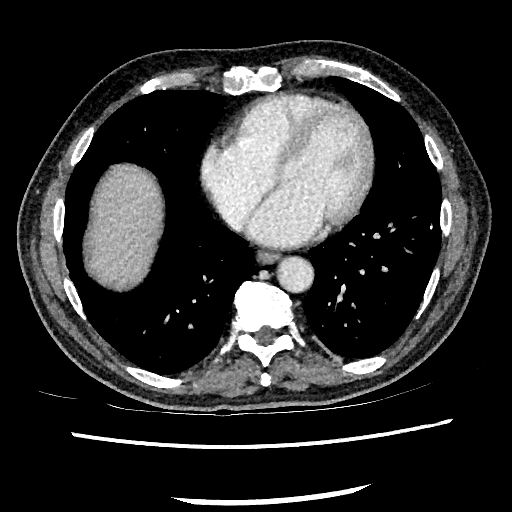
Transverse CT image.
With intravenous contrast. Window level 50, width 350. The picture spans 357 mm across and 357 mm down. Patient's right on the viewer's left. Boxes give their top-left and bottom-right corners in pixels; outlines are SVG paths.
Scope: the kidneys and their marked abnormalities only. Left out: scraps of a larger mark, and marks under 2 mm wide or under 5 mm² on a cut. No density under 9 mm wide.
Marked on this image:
The slice lies above the level of the kidneys, by about 8 cm; no kidney tissue is cut.